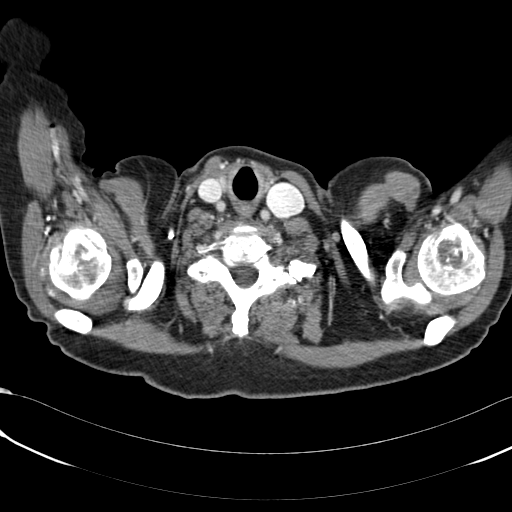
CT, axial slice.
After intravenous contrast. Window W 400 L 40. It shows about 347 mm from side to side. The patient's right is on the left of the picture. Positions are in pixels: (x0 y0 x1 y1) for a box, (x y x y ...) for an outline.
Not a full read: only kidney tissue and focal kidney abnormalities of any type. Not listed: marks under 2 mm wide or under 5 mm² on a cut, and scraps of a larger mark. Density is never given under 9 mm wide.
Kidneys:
No kidney is on this slice, which lies about 23 cm above the level of the kidneys.